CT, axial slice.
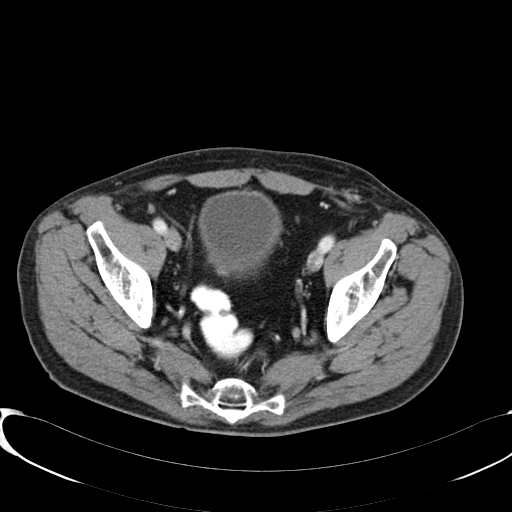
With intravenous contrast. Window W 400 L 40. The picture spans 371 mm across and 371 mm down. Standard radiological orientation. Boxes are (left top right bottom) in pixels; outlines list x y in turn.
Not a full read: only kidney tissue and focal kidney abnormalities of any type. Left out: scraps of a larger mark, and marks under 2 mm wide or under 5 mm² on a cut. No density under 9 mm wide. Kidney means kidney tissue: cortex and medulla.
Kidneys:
The slice lies below the level of the kidneys, by roughly 14 cm; no kidney tissue is cut.